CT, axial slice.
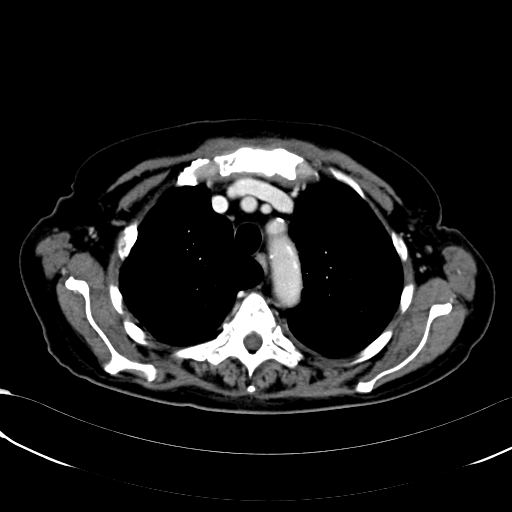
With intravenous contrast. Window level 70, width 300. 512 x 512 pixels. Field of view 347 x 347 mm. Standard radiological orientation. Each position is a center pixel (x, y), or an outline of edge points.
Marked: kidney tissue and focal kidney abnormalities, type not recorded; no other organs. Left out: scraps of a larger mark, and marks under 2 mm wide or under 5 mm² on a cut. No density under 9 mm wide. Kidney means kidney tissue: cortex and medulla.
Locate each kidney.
The slice lies above the level of the kidneys, by roughly 17 cm; no kidney tissue is cut.
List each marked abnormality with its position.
None.